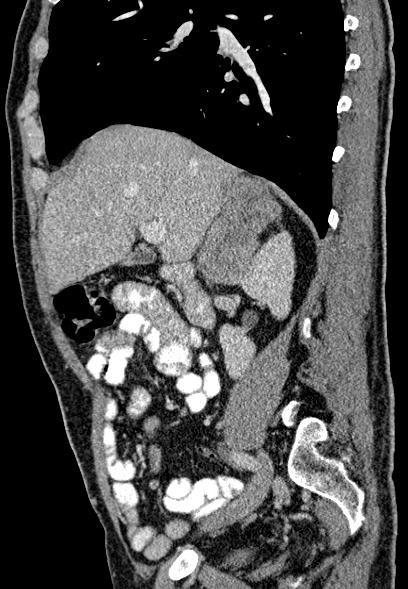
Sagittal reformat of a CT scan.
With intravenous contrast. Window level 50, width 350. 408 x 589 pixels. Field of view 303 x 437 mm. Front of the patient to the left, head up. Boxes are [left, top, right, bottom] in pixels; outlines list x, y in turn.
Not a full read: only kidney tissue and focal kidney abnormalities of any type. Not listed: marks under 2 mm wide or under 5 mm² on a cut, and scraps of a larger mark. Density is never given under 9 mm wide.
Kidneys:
Right kidney tissue: in two parts, outline [226, 327, 231, 328, 238, 334, 248, 336, 253, 343, 253, 355, 242, 373, 237, 377, 230, 375, 227, 371, 225, 349, 219, 339, 220, 331] and outline [281, 233, 287, 233, 290, 238, 290, 245, 292, 248, 293, 258, 296, 266, 293, 271, 292, 285, 288, 295, 288, 309, 287, 312, 281, 317, 274, 313, 265, 303, 249, 295, 242, 286, 242, 282, 259, 252, 272, 238].
No focal abnormality is recorded in the right kidney on this cut.